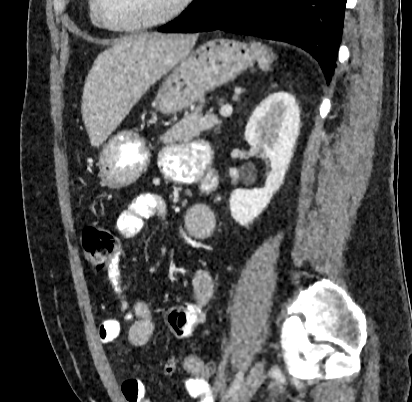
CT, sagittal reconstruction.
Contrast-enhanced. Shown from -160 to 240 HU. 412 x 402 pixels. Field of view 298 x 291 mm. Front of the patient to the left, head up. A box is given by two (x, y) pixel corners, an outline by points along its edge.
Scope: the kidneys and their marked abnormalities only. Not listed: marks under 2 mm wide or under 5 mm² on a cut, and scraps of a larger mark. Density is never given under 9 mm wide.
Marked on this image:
Left kidney tissue: (228, 90)-(302, 226).
The left kidney shows no marked abnormality here.